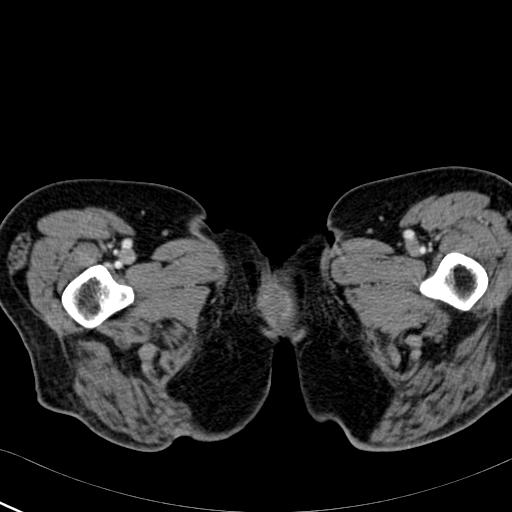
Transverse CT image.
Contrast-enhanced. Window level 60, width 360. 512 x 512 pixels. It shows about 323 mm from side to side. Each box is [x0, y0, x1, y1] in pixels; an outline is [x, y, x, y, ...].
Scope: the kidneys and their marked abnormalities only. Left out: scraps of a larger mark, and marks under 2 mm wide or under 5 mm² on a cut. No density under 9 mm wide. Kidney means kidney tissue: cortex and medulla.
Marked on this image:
This slice is roughly 22 cm below the level of the kidneys and shows no kidney.